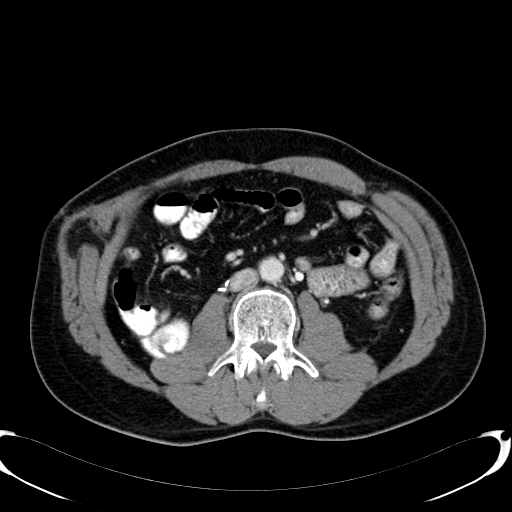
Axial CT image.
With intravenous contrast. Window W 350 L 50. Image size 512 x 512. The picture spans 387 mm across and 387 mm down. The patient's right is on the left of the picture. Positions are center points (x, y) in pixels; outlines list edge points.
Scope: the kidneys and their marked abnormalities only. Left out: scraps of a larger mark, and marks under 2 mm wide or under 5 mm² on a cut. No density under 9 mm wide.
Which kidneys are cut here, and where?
This slice is less than 3 cm below the level of the kidney and shows no kidney.
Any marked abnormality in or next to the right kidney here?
No.
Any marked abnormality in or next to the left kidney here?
No.